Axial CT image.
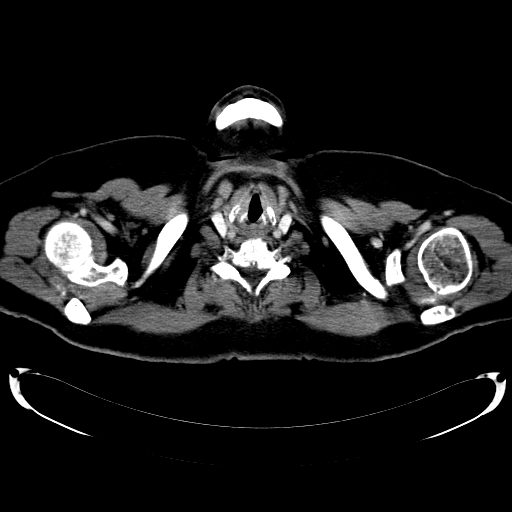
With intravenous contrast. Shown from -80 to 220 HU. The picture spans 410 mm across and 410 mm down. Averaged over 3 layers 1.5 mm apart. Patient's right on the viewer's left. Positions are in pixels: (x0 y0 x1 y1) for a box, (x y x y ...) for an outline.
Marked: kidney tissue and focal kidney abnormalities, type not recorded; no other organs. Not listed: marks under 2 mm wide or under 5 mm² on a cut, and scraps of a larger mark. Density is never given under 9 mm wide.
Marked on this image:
No kidney is on this slice, which lies roughly 34 cm above the level of the kidney.